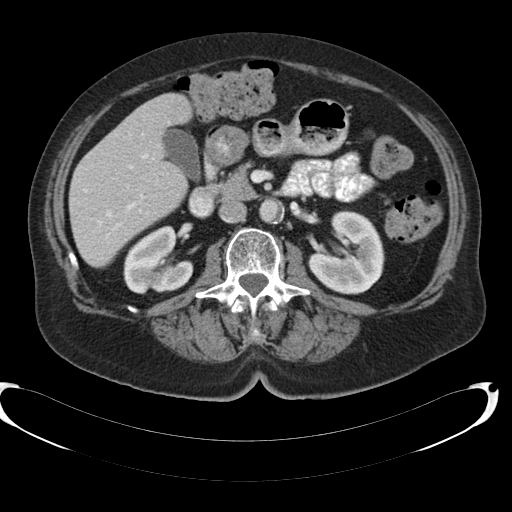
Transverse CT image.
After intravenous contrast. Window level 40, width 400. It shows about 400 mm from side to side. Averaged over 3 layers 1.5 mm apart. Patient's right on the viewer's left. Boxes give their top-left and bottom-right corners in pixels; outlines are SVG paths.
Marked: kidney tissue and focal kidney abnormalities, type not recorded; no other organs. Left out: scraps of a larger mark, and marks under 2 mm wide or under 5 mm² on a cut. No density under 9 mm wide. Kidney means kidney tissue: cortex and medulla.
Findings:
Right kidney x1=122 y1=225 x2=194 y2=295, at the level of its interpolar region. Left kidney x1=308 y1=209 x2=386 y2=295, at the level of its interpolar region.
No focal abnormality is marked in the right kidney on this image.